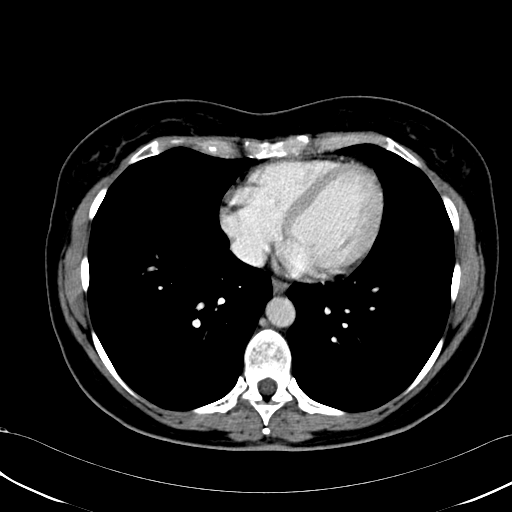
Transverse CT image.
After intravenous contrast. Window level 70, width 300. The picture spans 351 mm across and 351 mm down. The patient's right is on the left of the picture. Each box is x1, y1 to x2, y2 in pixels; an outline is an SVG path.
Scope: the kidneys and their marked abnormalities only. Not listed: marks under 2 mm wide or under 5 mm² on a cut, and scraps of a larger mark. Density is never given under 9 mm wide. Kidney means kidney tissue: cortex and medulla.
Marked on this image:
No kidney is on this slice, which lies roughly 7 cm above the level of the kidneys.